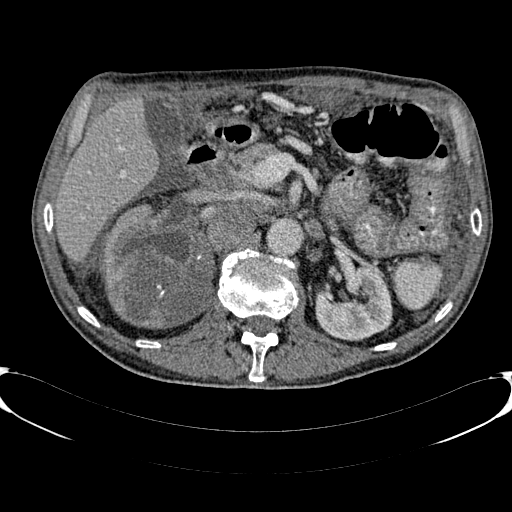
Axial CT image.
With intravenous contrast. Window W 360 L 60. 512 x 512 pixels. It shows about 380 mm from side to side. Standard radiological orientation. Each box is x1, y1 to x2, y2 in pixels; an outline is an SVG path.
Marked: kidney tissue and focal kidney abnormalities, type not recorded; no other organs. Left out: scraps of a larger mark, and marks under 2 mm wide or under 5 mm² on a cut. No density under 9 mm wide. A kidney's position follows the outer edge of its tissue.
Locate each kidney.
Right kidney tissue: outline M142 204L150 205L152 207L151 223L147 228V233L138 238L129 228H127L118 237L113 245L114 262L123 274V308L129 315L133 317L138 319H147L152 315L155 310V307H161L162 320L164 323L171 326L169 328L151 329L136 327L133 324L122 319L113 309L105 290L103 272L100 263V253L105 237L123 213L134 206Z. Left kidney tissue: outline M358 268L375 269L379 272L381 277L387 283L389 294L391 295L392 321L391 325L387 330L382 331L381 333L374 334L372 337L366 338L365 340H342L341 338L333 337L332 335L327 334L319 325L317 316L315 315V291L319 287L323 288V290L327 294L333 296L335 304L339 306L348 305L349 303H356L357 305L363 303L365 301V299L362 293L356 290L355 288H353L350 290L348 287V283L346 282V276L351 275L353 271H356Z; the slice crosses its interpolar region.
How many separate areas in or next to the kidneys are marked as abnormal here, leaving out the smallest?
One.
84 x 82 mm lesion of the right kidney, outline M126 228H130L138 236V241L141 245H152L175 260L183 263L187 262L189 244L193 235L197 231H202L204 237L213 252L215 259L214 277L212 281L213 292L210 301L206 307L197 312L193 317L175 326L166 325L163 323L161 318L160 307H156L152 316L148 319H137L128 315L123 309V275L114 263L113 258L114 241Z; average density 30 HU, lower than the kidney tissue beside it (about 65 HU).
No focal abnormality is marked in the left kidney on this image.